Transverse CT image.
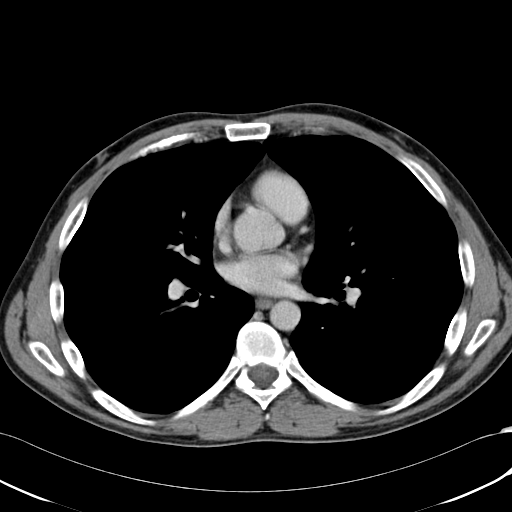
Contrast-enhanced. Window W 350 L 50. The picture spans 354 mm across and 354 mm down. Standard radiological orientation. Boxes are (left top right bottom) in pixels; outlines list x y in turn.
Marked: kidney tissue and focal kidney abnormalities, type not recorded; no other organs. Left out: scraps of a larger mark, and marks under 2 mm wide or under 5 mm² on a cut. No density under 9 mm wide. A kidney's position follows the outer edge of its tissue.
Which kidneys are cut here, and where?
The slice lies above the level of the kidneys, by about 14 cm; no kidney tissue is cut.
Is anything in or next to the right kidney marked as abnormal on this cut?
No.
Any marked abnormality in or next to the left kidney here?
No.